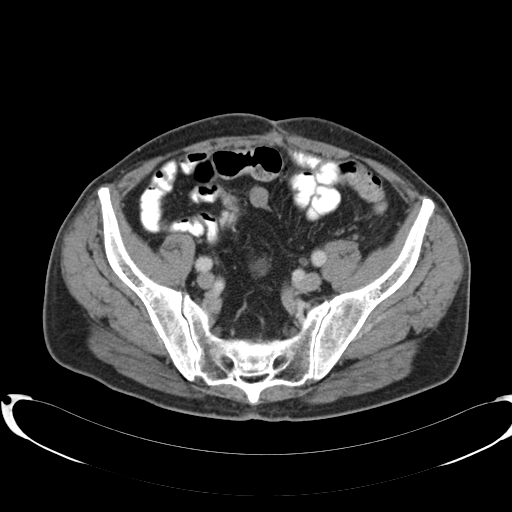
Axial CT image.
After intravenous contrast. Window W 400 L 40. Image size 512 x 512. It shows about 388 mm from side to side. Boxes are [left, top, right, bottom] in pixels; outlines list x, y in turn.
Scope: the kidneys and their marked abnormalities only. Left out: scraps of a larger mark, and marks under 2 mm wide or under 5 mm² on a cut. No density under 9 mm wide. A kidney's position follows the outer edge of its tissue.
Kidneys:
No kidney is on this slice, which lies about 8 cm below the level of the kidneys.